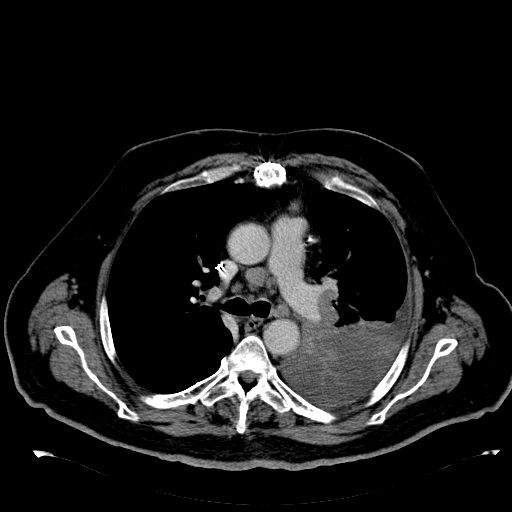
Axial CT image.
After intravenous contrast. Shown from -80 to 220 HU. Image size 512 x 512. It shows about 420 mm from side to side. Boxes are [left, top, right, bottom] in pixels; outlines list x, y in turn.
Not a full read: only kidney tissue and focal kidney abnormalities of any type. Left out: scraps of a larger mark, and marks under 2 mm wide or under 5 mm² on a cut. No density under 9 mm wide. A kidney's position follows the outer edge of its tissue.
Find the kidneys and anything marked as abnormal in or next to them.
This slice is roughly 18 cm above the level of the kidneys and shows no kidney.